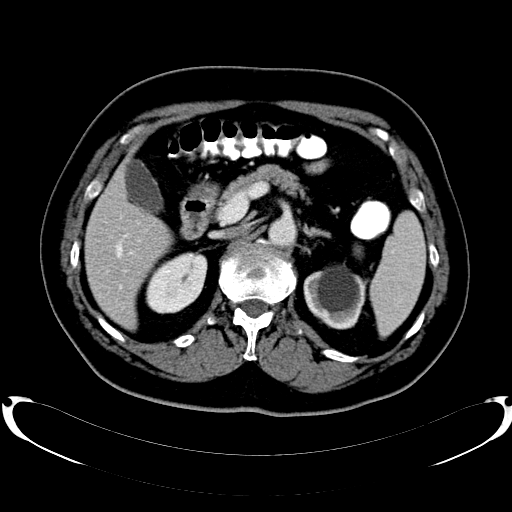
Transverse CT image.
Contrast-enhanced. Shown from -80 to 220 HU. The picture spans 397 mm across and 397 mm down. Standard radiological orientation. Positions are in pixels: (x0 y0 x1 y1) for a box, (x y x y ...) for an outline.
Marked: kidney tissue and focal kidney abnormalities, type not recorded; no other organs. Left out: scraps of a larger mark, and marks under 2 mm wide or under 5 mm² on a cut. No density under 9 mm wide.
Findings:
Right kidney tissue: (146 251 210 315), at the level of its upper third. Left kidney (301 270 367 331); the slice crosses its upper third.
No lesion is recorded in either kidney on this cut.